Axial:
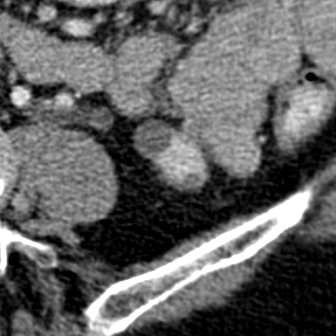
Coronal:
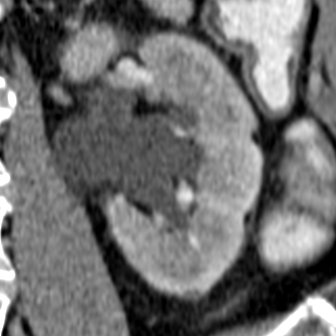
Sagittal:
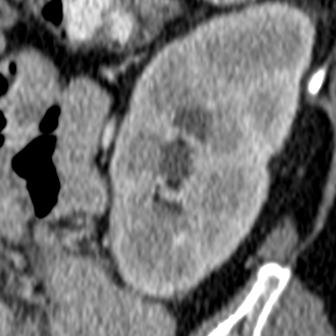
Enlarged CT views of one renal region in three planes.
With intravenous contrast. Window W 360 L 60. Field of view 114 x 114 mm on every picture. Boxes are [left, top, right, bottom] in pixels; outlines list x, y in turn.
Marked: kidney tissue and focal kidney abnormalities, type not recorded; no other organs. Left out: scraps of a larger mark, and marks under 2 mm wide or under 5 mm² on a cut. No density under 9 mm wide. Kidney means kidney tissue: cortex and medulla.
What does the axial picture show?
Left kidney tissue: outline [173, 129, 181, 130, 185, 136, 193, 138, 198, 147, 202, 149, 204, 157, 208, 159, 208, 182, 206, 182, 198, 192, 182, 192, 179, 188, 167, 186, 167, 184, 159, 178, 158, 173, 152, 166, 152, 160, 155, 159, 161, 151, 169, 147, 169, 143, 173, 137], cut through its lower pole.
14 x 12 mm focal abnormality of the left kidney, anteromedial part, outline [148, 122, 160, 122, 163, 124, 167, 124, 173, 128, 173, 138, 169, 144, 169, 148, 162, 151, 156, 157, 156, 159, 151, 159, 149, 157, 145, 157, 142, 155, 136, 146, 136, 132, 138, 128]; about 25 HU inside, hypodense to the adjacent parenchyma (115 HU). The left kidney has a focal abnormality of 6 x 4 mm, at [184, 172, 202, 188].
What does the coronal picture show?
Left kidney tissue: in two parts, outline [85, 26, 102, 26, 112, 30, 118, 38, 119, 47, 113, 60, 100, 71, 90, 77, 77, 79, 65, 68, 65, 50, 68, 42, 75, 35, 79, 34, 82, 27] and outline [168, 36, 190, 40, 214, 53, 229, 77, 244, 93, 247, 103, 253, 112, 255, 119, 254, 142, 259, 147, 262, 158, 260, 190, 254, 206, 246, 218, 246, 233, 243, 250, 226, 274, 206, 295, 200, 297, 198, 296, 199, 293, 197, 291, 189, 291, 187, 292, 192, 295, 191, 299, 181, 299, 163, 294, 154, 287, 148, 285, 119, 249, 115, 236, 111, 232, 106, 209, 111, 198, 122, 197, 142, 215, 156, 216, 170, 225, 180, 224, 192, 209, 192, 195, 196, 180, 199, 151, 191, 135, 191, 120, 188, 117, 187, 111, 172, 109, 165, 102, 156, 100, 149, 95, 148, 73, 140, 68, 136, 56, 137, 50, 145, 43].
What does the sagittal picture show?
Left kidney tissue: outline [269, 1, 293, 4, 304, 12, 311, 14, 315, 30, 313, 36, 313, 51, 300, 102, 296, 109, 294, 125, 281, 152, 271, 164, 270, 183, 267, 188, 265, 204, 258, 215, 257, 222, 247, 235, 246, 240, 232, 253, 231, 258, 221, 268, 217, 269, 211, 276, 206, 277, 190, 295, 183, 299, 164, 300, 150, 298, 139, 293, 124, 279, 108, 242, 109, 163, 113, 156, 118, 130, 128, 114, 132, 93, 156, 54, 186, 38, 203, 22, 222, 13, 234, 13, 248, 5, 264, 4].